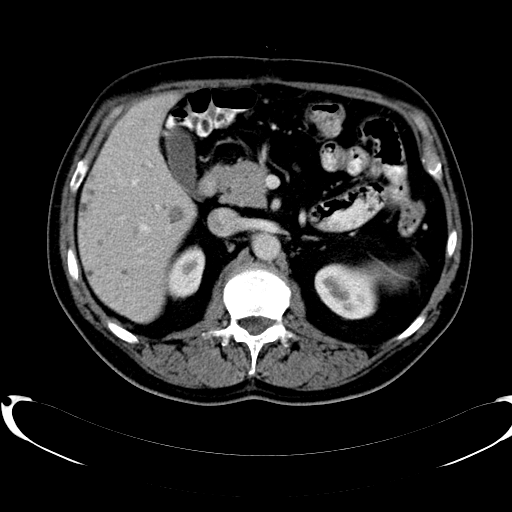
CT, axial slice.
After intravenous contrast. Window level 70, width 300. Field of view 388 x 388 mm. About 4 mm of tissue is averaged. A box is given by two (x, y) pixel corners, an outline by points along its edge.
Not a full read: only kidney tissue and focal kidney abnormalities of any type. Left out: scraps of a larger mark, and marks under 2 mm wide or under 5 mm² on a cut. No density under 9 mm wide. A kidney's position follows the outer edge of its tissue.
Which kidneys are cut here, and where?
Right kidney tissue: (166, 246)-(207, 298), at the level of its upper third. The left renal parenchyma is at (313, 263)-(378, 321); the slice crosses its upper third.
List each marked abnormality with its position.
No focal abnormality is marked in either kidney on this image.